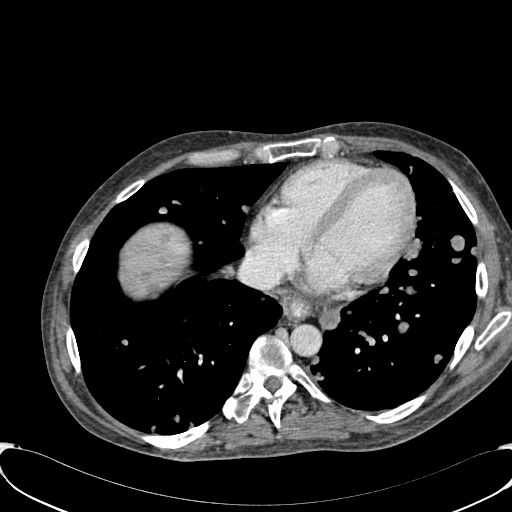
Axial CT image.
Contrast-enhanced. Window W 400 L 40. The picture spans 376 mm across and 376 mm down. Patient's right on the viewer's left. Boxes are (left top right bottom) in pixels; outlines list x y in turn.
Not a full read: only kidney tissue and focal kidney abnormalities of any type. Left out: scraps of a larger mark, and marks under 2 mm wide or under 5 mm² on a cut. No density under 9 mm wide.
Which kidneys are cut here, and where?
No kidney is on this slice, which lies about 9 cm above the level of the kidneys.
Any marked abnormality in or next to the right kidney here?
No.
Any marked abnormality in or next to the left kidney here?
No.